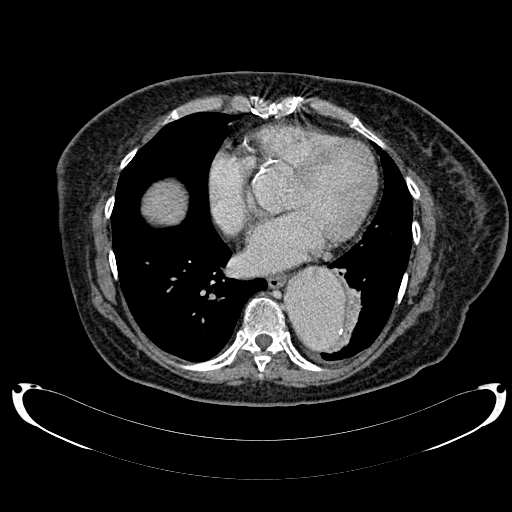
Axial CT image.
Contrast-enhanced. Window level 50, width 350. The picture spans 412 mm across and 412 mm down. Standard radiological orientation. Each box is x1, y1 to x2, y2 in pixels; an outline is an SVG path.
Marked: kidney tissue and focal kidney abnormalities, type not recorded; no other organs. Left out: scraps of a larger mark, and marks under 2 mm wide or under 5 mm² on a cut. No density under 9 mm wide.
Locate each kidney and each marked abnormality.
No kidney is on this slice, which lies about 9 cm above the level of the kidneys.